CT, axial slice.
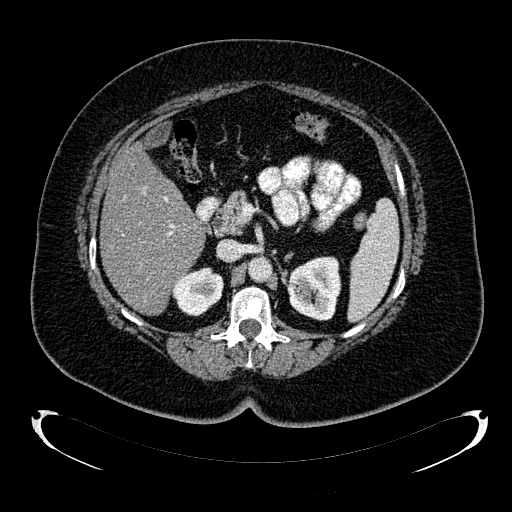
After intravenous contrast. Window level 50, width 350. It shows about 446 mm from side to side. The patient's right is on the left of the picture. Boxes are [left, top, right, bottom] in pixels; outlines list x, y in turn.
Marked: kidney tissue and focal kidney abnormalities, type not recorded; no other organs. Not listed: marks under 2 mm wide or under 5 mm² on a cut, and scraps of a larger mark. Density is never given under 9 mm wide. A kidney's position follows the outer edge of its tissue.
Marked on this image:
The right renal parenchyma is at [172, 267, 225, 317]; the slice crosses its upper pole. The left renal parenchyma is at [286, 255, 342, 323], cut through its upper pole.
Left renal focal lesion, at [303, 294, 312, 303]; only its edge is cut here.
The right kidney shows no marked focal lesion here.